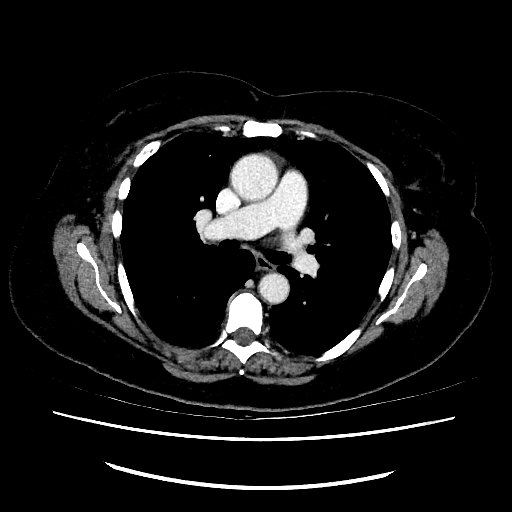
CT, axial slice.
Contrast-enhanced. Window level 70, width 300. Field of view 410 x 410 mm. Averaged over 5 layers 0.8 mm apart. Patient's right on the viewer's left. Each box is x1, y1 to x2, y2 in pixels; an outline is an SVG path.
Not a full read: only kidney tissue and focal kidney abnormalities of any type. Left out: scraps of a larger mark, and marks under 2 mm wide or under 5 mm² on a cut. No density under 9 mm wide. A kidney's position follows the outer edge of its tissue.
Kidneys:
No kidney is on this slice, which lies roughly 14 cm above the level of the kidneys.